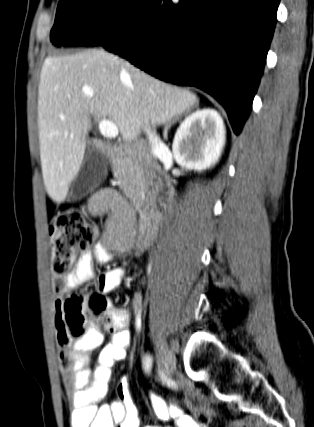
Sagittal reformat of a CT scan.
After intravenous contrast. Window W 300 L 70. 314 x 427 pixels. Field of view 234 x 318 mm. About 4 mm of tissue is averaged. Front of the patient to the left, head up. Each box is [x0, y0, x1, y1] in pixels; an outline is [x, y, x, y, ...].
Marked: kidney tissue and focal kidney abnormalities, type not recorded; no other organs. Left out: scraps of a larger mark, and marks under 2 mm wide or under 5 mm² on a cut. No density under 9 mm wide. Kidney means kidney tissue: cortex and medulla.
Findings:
The right renal parenchyma is at [170, 105, 227, 171].
The right kidney shows no marked lesion here.